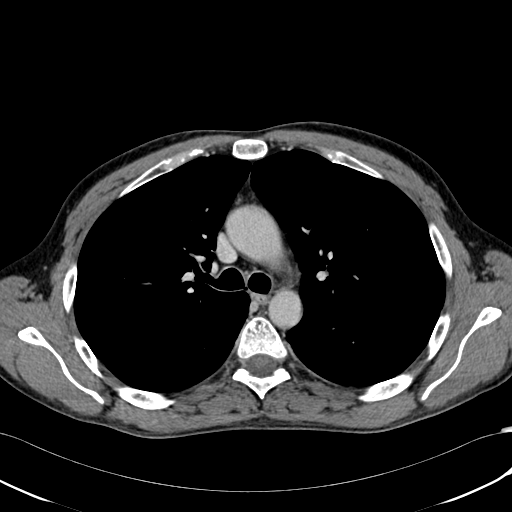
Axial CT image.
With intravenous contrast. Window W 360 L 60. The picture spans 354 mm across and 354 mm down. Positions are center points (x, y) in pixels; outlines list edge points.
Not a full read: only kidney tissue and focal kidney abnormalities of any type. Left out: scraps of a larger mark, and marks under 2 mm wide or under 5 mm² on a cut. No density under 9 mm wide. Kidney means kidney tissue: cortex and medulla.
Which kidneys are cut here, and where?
The slice lies above the level of the kidneys, by about 20 cm; no kidney tissue is cut.
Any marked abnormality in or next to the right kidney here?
No.
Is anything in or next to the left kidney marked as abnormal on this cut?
No.